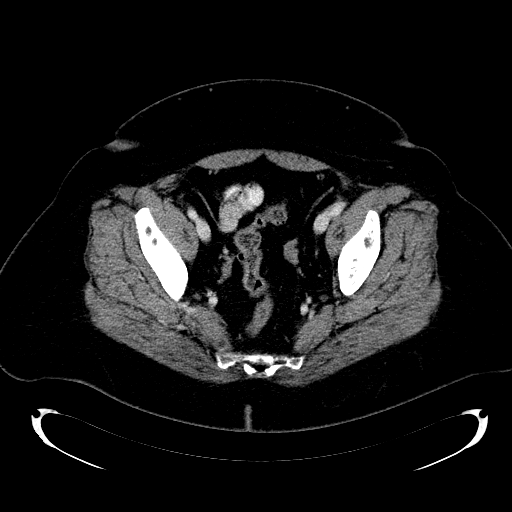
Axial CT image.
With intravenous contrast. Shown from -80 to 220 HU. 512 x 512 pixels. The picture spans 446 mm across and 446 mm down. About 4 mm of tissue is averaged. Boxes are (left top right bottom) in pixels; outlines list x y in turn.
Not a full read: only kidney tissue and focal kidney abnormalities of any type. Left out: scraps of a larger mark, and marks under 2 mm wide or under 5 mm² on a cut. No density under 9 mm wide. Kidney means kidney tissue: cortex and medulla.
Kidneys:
No kidney is on this slice, which lies roughly 11 cm below the level of the kidneys.